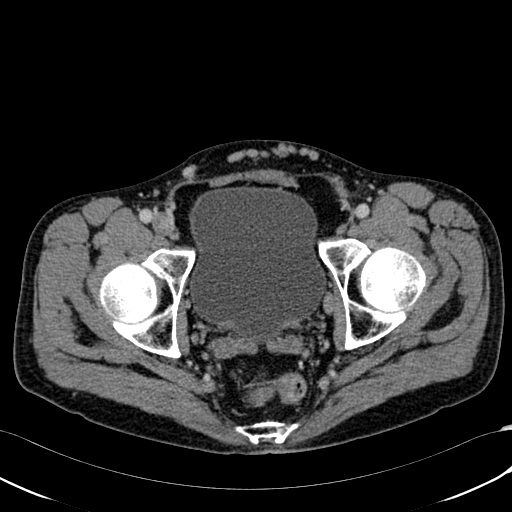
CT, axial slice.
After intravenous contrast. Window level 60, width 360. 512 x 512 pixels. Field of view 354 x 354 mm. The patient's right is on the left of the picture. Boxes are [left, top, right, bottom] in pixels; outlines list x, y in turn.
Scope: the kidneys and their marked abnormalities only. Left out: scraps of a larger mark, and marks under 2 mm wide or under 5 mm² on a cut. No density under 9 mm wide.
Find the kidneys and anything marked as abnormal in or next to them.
The slice lies below the level of the kidneys, by about 16 cm; no kidney tissue is cut.